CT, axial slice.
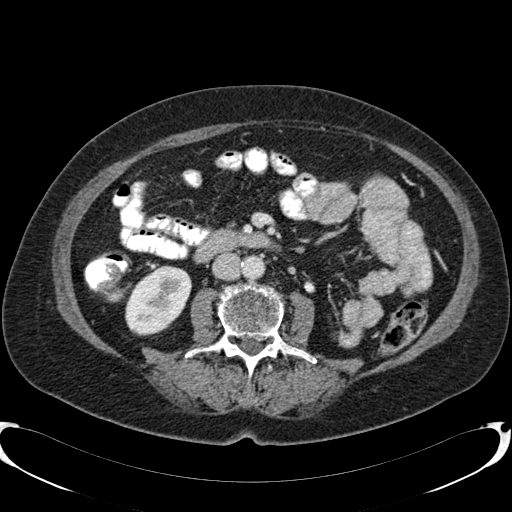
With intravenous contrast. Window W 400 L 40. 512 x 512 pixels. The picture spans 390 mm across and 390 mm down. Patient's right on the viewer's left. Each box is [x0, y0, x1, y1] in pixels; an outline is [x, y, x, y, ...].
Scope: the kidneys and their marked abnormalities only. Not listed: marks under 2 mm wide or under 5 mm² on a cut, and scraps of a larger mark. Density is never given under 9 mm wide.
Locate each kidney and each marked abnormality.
Right kidney tissue: outline [164, 267, 181, 269, 188, 274, 190, 284, 192, 285, 192, 288, 190, 289, 189, 297, 186, 300, 184, 309, 181, 311, 179, 316, 165, 330, 158, 333, 152, 333, 151, 335, 143, 335, 137, 337, 138, 335, 135, 331, 130, 332, 129, 325, 127, 324, 127, 302, 129, 301, 135, 286, 144, 277, 149, 276, 155, 270], cut through its lower third. The left kidney is not seen on this cut.
The right kidney has a focal lesion of 6 mm, posterolateral part, at [129, 330, 139, 338].